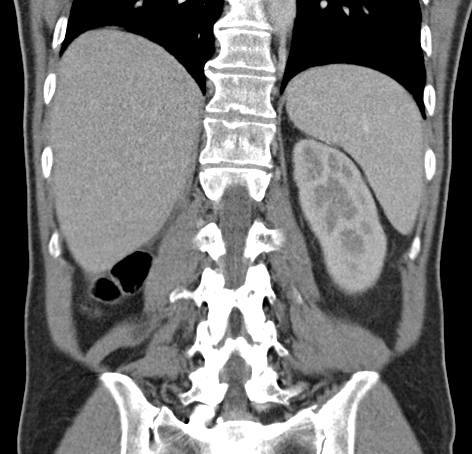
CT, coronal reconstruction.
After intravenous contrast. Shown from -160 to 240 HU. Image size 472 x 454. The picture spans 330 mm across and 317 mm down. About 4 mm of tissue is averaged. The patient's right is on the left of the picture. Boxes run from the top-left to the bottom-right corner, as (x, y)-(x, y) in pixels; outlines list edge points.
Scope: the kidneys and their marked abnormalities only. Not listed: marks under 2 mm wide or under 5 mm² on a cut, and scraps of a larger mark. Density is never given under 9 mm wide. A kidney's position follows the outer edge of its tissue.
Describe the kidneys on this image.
The right kidney is not seen on this cut. Left kidney tissue: (291, 137)-(389, 295).
No focal abnormality is marked in the left kidney on this image.